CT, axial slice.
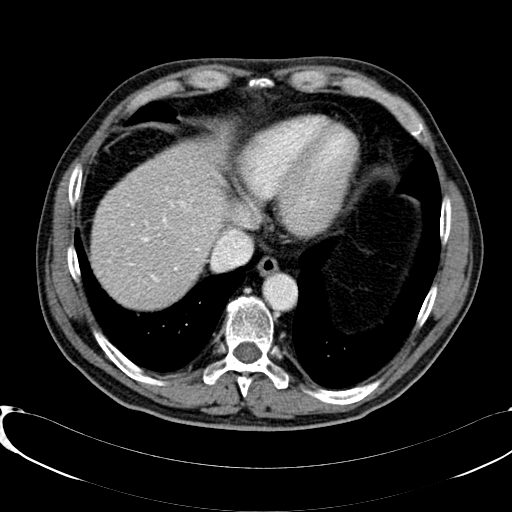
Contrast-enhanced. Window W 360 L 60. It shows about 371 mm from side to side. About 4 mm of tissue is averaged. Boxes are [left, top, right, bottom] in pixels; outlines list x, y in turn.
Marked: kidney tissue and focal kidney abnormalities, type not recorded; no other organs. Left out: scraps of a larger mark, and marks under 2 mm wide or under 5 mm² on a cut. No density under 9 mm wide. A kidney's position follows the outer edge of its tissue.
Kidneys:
No kidney is on this slice, which lies about 7 cm above the level of the kidneys.